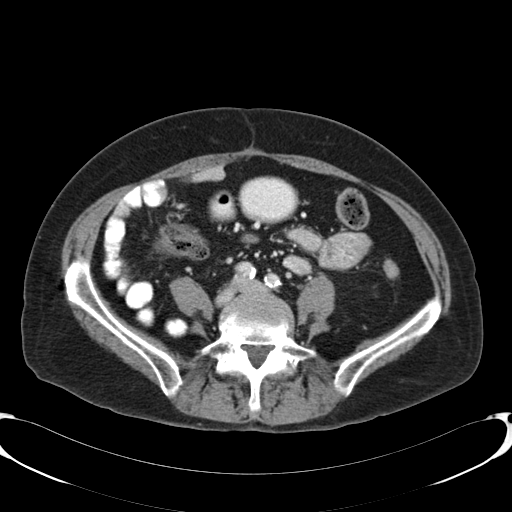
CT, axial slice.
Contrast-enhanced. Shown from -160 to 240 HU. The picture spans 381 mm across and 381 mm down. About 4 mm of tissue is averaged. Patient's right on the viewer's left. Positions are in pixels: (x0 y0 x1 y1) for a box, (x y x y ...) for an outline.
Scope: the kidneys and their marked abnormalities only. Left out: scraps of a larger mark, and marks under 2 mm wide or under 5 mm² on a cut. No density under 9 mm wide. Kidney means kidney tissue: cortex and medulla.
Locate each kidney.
The slice lies below the level of the kidney, by less than 3 cm; no kidney tissue is cut.
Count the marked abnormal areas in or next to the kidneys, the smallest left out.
None.